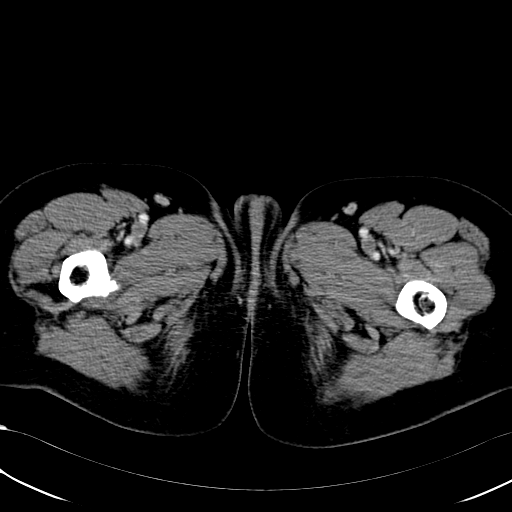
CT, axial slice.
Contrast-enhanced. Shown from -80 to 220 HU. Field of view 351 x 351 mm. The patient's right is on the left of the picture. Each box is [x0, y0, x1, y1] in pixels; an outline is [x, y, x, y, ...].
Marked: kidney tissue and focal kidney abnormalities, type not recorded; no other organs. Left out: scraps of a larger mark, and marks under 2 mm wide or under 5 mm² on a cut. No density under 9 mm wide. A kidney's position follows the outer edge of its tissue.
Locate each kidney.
This slice is about 24 cm below the level of the kidneys and shows no kidney.
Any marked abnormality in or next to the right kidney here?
No.
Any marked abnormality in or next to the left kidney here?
No.